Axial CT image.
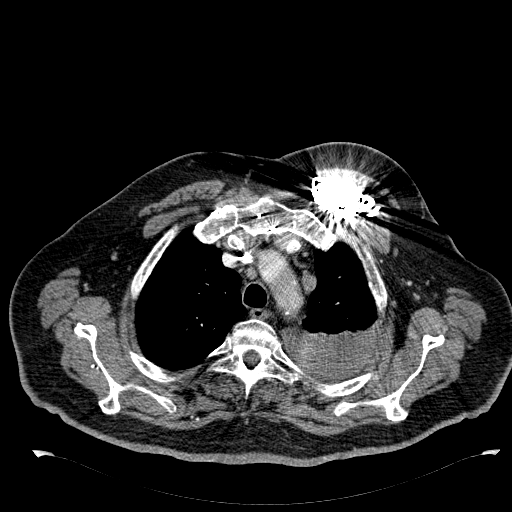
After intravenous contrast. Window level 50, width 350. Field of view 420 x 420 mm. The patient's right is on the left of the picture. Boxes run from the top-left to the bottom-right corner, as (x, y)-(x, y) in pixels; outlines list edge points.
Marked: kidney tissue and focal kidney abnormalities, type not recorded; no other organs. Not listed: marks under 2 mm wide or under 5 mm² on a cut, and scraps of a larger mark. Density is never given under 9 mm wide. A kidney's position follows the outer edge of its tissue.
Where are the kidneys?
This slice is roughly 22 cm above the level of the kidneys and shows no kidney.
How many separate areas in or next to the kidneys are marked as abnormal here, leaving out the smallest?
None.